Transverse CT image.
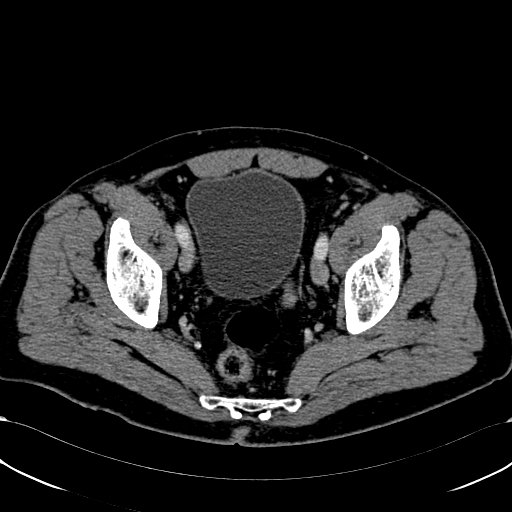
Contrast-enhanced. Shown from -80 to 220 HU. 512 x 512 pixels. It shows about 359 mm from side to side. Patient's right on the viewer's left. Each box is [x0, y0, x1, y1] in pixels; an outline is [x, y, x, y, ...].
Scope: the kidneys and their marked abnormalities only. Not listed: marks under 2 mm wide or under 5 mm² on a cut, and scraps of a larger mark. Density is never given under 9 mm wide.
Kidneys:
No kidney is on this slice, which lies about 12 cm below the level of the kidneys.